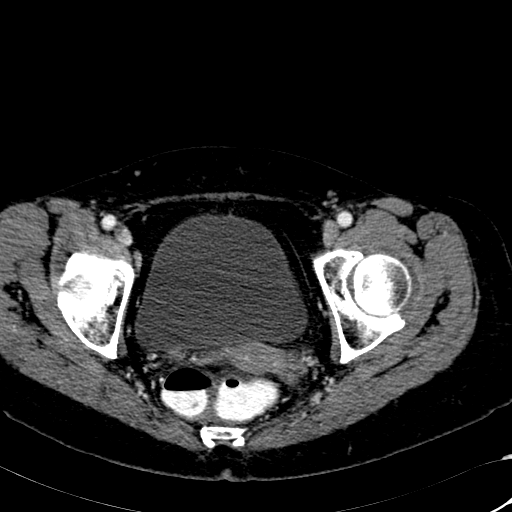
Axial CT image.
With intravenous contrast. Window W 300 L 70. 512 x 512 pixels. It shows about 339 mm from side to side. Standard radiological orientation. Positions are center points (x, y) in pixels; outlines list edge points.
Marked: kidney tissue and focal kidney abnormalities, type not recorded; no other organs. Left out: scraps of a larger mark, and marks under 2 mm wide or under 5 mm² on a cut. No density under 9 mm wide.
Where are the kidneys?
The slice lies below the level of the kidney, by about 15 cm; no kidney tissue is cut.
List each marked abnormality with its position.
None.